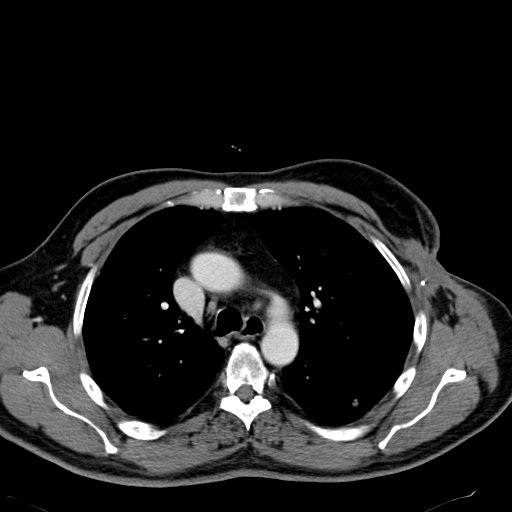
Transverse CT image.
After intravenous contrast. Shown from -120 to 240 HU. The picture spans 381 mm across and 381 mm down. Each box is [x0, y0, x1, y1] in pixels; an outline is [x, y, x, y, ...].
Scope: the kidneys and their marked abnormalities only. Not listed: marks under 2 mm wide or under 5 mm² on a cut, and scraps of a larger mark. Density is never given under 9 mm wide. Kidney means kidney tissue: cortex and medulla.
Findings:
This slice is about 18 cm above the level of the kidneys and shows no kidney.